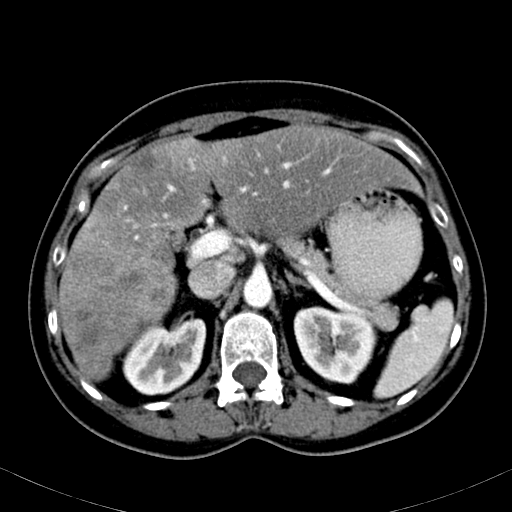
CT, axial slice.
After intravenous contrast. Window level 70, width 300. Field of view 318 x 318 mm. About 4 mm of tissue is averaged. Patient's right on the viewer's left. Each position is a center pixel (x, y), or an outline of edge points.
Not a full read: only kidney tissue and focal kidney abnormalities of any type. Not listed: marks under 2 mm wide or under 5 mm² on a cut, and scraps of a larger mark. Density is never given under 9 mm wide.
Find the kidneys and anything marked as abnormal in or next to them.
Right kidney tissue: outline (199, 319) (202, 320) (206, 326) (206, 343) (205, 341) (199, 366) (189, 381) (176, 390) (168, 394) (162, 395) (148, 396) (134, 388) (124, 375) (123, 363) (127, 354) (135, 343) (147, 331) (156, 327) (165, 328) (169, 332) (174, 327) (177, 327) (191, 320); the slice crosses its upper third. Left kidney tissue: outline (313, 306) (322, 306) (331, 311) (356, 315) (366, 320) (373, 326) (373, 352) (369, 362) (366, 365) (366, 368) (362, 371) (358, 378) (355, 380) (356, 381) (353, 383) (346, 384) (329, 380) (313, 370) (304, 359) (295, 336) (294, 318) (302, 309); the slice crosses its upper third.
No focal abnormality is marked in either kidney on this image.